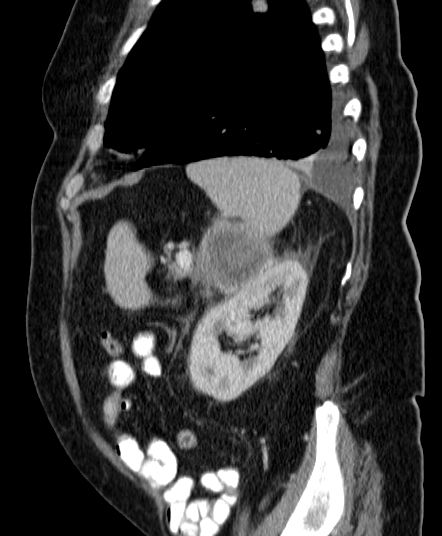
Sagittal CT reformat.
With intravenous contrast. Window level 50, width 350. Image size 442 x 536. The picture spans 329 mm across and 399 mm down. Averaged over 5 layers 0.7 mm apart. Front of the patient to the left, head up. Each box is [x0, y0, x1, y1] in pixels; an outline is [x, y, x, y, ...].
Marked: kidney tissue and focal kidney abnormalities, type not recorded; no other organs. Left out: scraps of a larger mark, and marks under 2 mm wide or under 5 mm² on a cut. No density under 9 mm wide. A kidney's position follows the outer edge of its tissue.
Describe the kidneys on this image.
Left kidney tissue: outline [283, 260, 297, 260, 306, 270, 308, 275, 307, 293, 296, 325, 295, 334, 284, 348, 278, 359, 276, 360, 272, 369, 266, 375, 236, 399, 228, 403, 219, 403, 212, 397, 198, 391, 194, 387, 190, 377, 189, 359, 193, 338, 197, 328, 202, 319, 205, 317, 205, 315, 211, 310, 218, 306, 222, 306, 228, 300, 231, 300, 257, 276, 266, 274, 268, 266, 270, 264, 280, 262].
| Finding and side | Description | Size on this cut | Attenuation | Position |
|---|---|---|---|---|
| mass next to the left kidney | more likely arising from the adrenal gland than from the kidney | 53 mm | average density 45 HU, hypodense to the adjacent parenchyma (110 HU) | outline [220, 221, 230, 222, 237, 228, 240, 228, 254, 240, 258, 242, 263, 242, 266, 245, 260, 267, 260, 273, 253, 279, 232, 286, 219, 286, 202, 277, 203, 244, 211, 228, 217, 222] |